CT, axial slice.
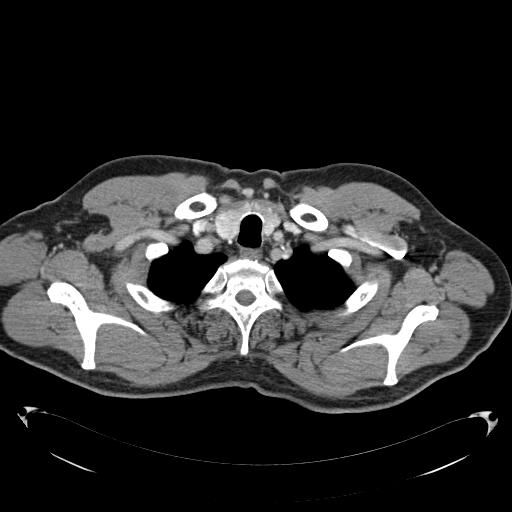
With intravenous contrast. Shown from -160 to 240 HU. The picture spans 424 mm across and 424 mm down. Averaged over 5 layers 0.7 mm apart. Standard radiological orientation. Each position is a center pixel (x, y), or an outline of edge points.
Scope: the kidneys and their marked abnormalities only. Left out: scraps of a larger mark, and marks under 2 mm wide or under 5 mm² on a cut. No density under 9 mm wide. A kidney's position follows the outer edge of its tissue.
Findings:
No kidney is on this slice, which lies roughly 26 cm above the level of the kidney.